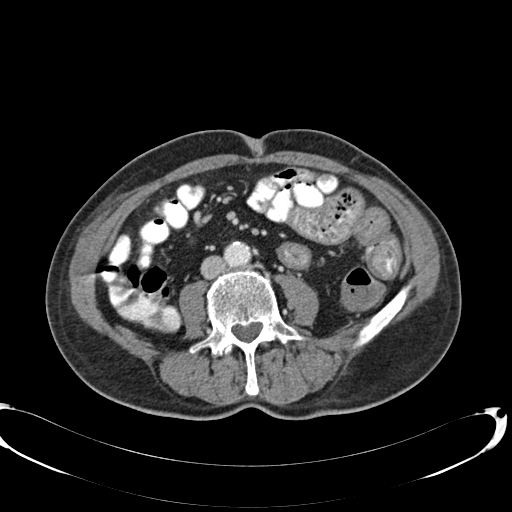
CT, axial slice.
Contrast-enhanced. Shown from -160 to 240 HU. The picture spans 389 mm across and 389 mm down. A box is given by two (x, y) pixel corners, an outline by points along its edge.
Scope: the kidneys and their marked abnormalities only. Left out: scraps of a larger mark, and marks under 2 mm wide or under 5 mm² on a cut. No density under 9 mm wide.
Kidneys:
No kidney is on this slice, which lies less than 3 cm below the level of the kidney.